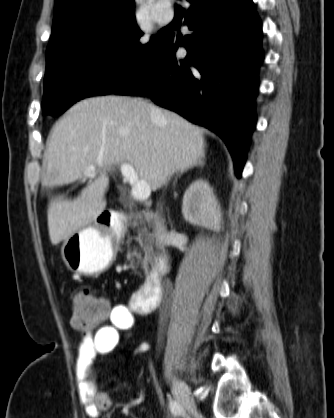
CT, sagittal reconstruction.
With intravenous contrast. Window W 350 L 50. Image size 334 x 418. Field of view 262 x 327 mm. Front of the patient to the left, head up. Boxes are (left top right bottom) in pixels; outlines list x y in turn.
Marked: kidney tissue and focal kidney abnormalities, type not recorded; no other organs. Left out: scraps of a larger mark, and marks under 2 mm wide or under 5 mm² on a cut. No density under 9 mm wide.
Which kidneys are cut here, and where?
Right kidney tissue: outline (197 180 207 182 209 186 212 188 213 195 216 200 216 204 219 209 222 222 220 226 217 228 195 225 189 222 182 214 182 203 185 192 190 185).
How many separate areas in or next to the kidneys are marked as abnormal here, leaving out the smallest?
None.
No focal lesion is recorded in the right kidney on this cut.